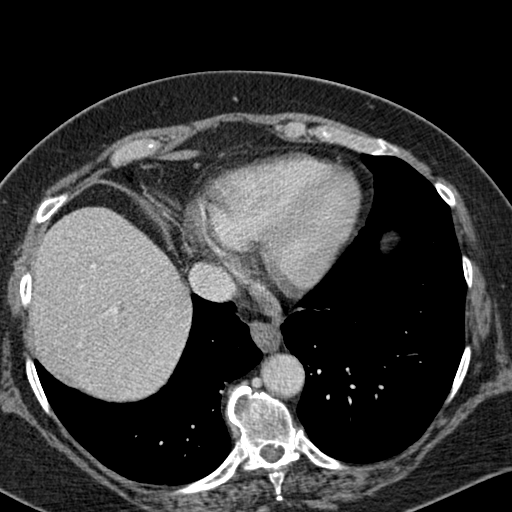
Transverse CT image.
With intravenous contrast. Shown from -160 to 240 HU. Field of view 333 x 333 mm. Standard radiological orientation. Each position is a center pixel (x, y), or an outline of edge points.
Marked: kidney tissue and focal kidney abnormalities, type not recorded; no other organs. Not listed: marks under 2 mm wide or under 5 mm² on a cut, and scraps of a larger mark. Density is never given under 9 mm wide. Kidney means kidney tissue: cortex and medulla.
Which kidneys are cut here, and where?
The slice lies above the level of the kidneys, by roughly 6 cm; no kidney tissue is cut.
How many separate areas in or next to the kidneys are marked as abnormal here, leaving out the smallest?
None.